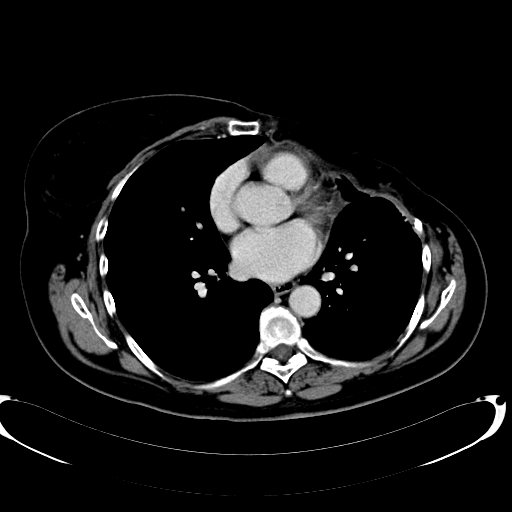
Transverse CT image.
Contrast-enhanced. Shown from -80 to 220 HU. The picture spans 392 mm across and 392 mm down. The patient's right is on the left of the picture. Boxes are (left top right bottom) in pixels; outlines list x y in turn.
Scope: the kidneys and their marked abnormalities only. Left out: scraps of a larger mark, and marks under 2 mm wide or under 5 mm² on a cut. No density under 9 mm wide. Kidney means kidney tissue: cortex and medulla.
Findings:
This slice is about 12 cm above the level of the kidneys and shows no kidney.